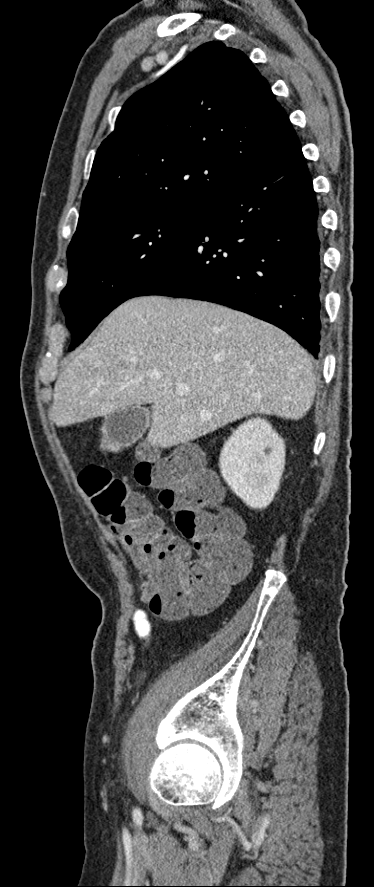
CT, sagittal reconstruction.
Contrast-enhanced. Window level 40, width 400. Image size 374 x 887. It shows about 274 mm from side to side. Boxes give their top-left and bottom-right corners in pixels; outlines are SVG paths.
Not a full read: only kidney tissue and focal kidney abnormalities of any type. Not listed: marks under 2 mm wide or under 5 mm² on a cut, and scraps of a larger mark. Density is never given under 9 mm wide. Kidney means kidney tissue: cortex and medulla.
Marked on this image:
The right renal parenchyma is at x1=217 y1=417 x2=288 y2=510.
6 x 5 mm abnormality of the right kidney, posterior part, at x1=263 y1=446 x2=272 y2=455.